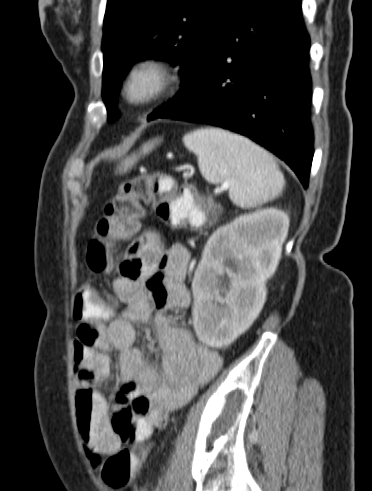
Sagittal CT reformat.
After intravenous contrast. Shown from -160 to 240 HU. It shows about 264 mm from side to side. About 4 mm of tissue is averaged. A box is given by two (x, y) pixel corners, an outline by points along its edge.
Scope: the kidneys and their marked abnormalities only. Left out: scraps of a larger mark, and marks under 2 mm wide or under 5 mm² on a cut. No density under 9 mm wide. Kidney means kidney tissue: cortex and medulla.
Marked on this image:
The left renal parenchyma is at (190, 205)-(291, 351).